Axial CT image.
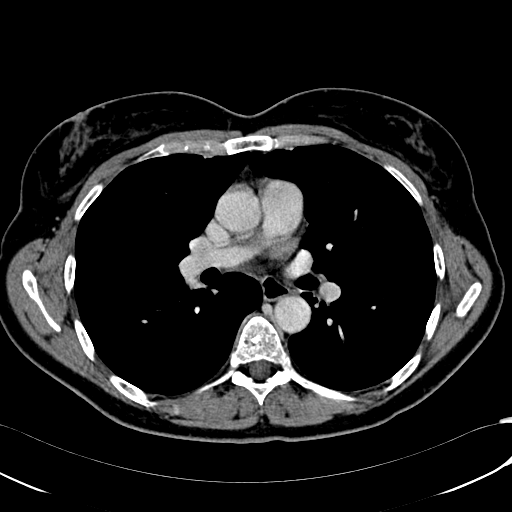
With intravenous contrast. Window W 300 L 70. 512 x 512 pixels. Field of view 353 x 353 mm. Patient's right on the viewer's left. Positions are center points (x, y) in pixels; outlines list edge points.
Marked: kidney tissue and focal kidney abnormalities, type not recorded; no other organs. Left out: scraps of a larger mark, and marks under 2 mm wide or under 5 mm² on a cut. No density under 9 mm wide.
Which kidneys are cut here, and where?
The slice lies above the level of the kidneys, by about 14 cm; no kidney tissue is cut.
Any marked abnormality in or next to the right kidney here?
No.
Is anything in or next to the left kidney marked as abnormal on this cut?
No.